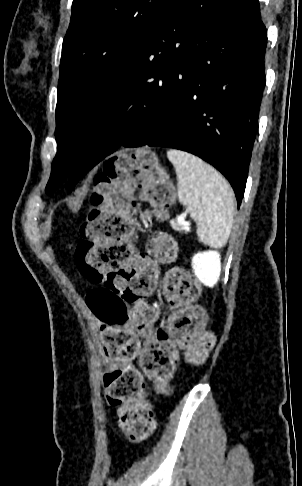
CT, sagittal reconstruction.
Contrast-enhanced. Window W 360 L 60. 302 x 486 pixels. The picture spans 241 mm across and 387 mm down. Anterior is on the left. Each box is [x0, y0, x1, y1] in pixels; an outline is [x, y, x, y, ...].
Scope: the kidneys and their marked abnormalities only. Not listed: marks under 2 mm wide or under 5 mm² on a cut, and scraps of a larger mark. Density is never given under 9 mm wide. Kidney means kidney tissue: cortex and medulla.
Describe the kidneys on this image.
The left renal parenchyma is at [190, 249, 223, 289].
No focal abnormality is marked in the left kidney on this image.